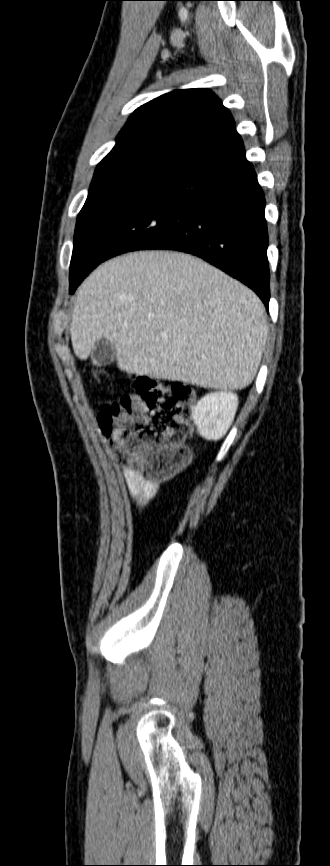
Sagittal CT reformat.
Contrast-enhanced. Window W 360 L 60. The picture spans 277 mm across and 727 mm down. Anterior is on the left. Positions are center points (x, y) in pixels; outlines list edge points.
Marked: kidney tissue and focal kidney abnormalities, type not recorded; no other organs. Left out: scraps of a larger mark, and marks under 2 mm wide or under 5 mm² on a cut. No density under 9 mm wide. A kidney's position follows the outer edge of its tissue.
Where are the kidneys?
Right kidney tissue: outline (212, 393) (231, 393) (238, 399) (237, 409) (230, 421) (229, 429) (222, 438) (204, 439) (199, 434) (192, 420) (192, 407) (201, 398).
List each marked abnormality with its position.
No lesion is recorded in the right kidney on this cut.